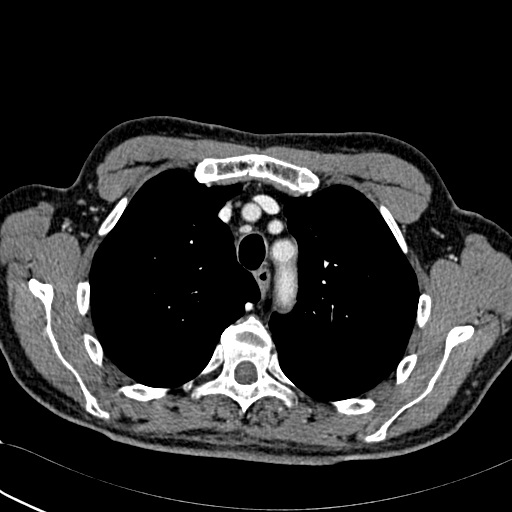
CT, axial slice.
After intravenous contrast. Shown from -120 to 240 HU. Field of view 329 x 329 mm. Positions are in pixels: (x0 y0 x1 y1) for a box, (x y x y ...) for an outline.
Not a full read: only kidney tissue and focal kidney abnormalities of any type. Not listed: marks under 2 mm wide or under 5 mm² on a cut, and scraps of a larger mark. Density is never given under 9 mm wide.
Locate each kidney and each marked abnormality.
This slice is roughly 21 cm above the level of the kidney and shows no kidney.